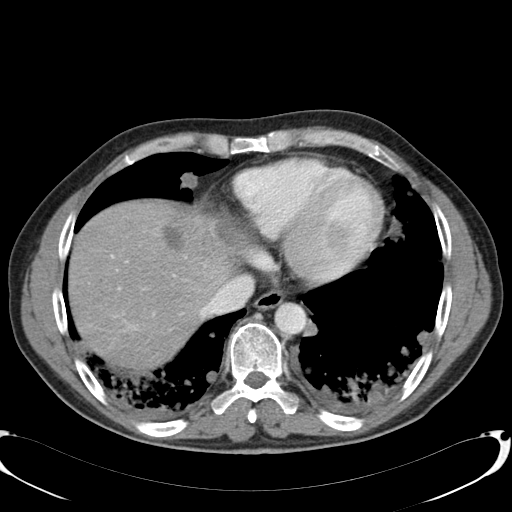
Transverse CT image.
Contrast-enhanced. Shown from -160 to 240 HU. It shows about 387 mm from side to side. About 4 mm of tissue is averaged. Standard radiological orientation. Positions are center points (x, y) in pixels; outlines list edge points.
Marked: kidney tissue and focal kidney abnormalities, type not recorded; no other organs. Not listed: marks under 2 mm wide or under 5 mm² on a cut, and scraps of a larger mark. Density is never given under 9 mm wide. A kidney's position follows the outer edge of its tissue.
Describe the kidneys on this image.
This slice is roughly 6 cm above the level of the kidney and shows no kidney.